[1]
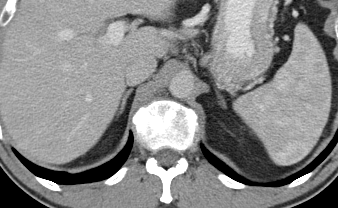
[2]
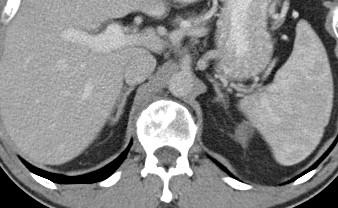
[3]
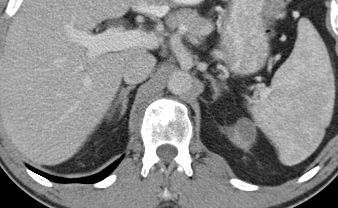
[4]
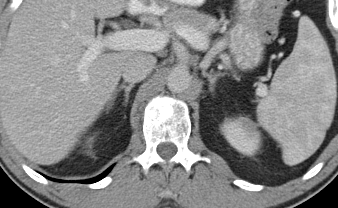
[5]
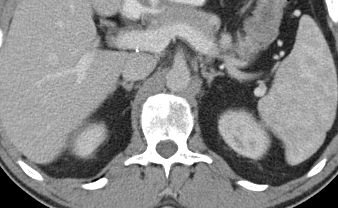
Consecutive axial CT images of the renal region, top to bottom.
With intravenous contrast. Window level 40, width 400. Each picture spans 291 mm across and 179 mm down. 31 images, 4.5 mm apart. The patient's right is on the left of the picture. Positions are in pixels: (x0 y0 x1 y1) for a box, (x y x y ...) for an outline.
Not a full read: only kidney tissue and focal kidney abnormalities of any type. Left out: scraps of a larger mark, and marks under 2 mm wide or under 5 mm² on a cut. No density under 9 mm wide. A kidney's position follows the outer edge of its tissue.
The left kidney comes into view on image 3. Right kidney: first seen on image 4. On image 3, left kidney outline (235 124 237 124 238 133 245 140 254 139 249 152 245 152 241 148 239 148 233 144 226 134 226 129). Abnormality of the left kidney, upper third, 20 mm, on images 2 to 4, widest on image 3 at (236 117 256 141); mean about 30 HU.
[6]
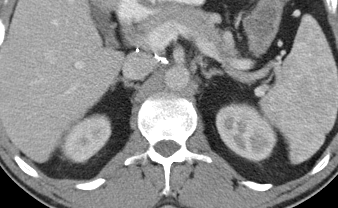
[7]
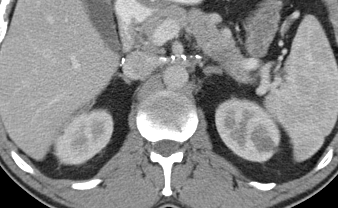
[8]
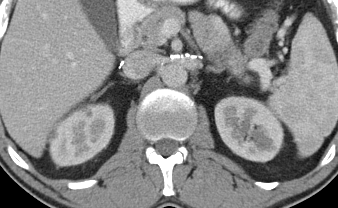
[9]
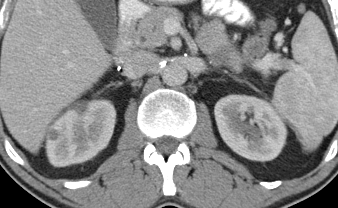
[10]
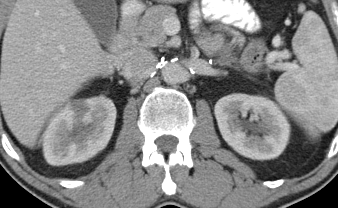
On image 8, right kidney outline (98 104 108 104 113 109 114 112 114 132 109 143 93 158 85 162 82 162 81 164 58 166 53 161 50 153 51 141 57 135 57 126 73 111 85 111 85 114 90 117 93 114 90 106 97 106) and left kidney (213 94 285 164). 12 mm abnormality of the right kidney, lateral upper third, seen from image 8 to 9; on image 9 it is at (45 126 60 141); average density 45 HU, hypodense to the adjacent parenchyma (105 HU). Abnormality of the right kidney, anterior part, at the junction of the middle third and upper third, 16 mm, seen from image 8 to 10; on image 9 it is at (69 100 90 115); about 30 HU inside, darker than the nearby kidney tissue (about 110 HU).
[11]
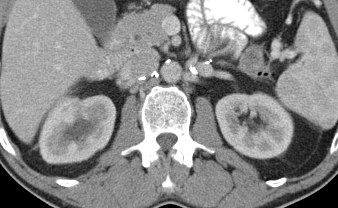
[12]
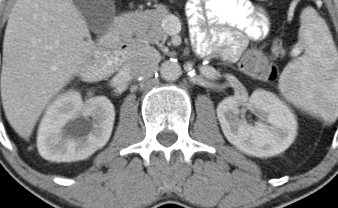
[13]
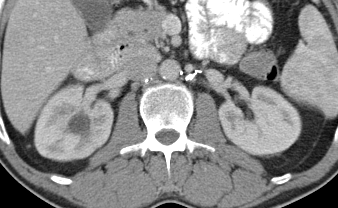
On image 13, right kidney (33 83 116 163) and left kidney (218 84 303 157).
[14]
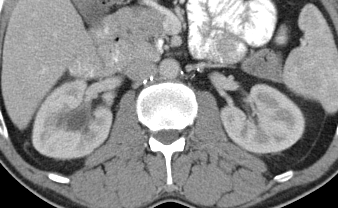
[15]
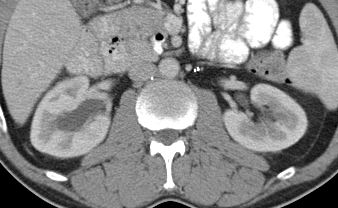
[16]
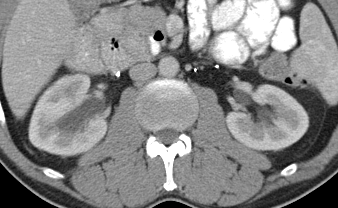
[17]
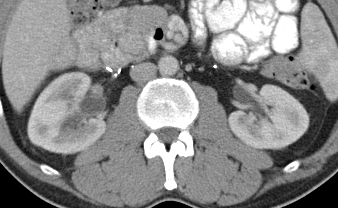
Image 15: right kidney (29 74 111 159) and left kidney (222 81 310 154). The right kidney shows an abnormality that goes on past image 17.
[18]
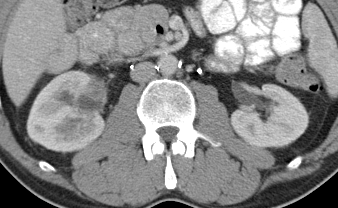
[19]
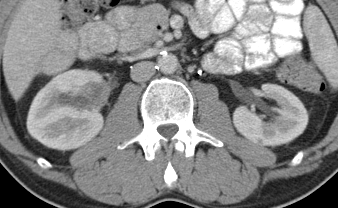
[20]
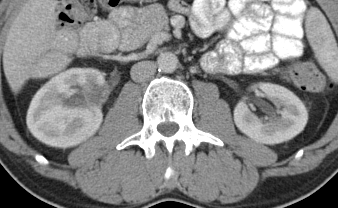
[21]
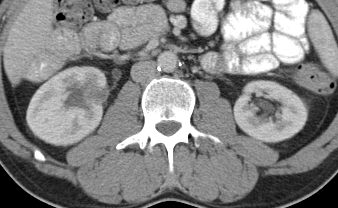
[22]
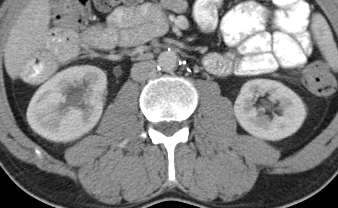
On image 22, right kidney (24 64 109 144) and left kidney (233 77 309 142). The right kidney has an abnormality of 17 mm, anteromedial part, at the junction of the lower third and middle third, seen from image 17 to 19; on image 18 it is at (86 78 105 98); average density 50 HU, darker than the nearby kidney tissue (about 90 HU). 6 mm abnormality of the left kidney, posteromedial middle third, on image 19 at (257 138 264 147).
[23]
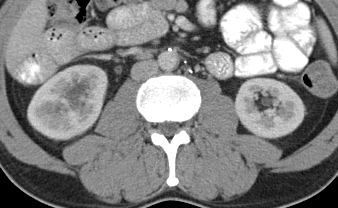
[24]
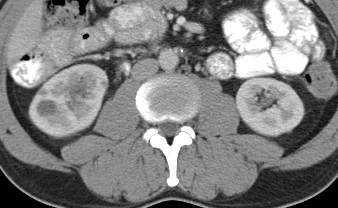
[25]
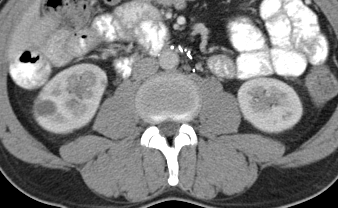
Image 24: right kidney (27 62 109 139) and left kidney (235 76 306 138). Abnormality of the right kidney, medial lower third, 7 mm, on images 24 to 25, widest on image 24 at (101 78 109 88). A further abnormality on the right goes on past image 25.
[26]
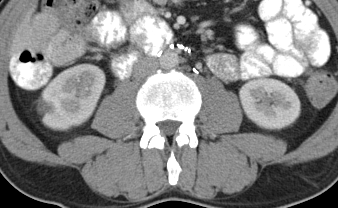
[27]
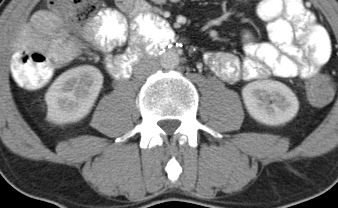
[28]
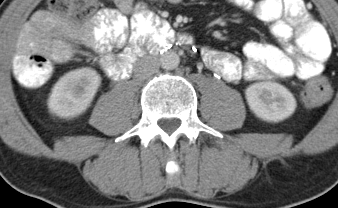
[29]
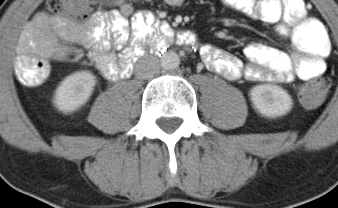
Image 27: right kidney (43 64 105 126) and left kidney (241 78 300 127). The right kidney has an abnormality of 16 mm, lateral lower third, seen from image 23 to 26; on image 25 it is at (35 99 56 117); attenuation near 25 HU, lower than the kidney tissue beside it (about 115 HU).
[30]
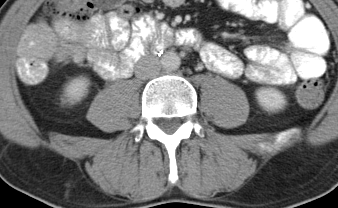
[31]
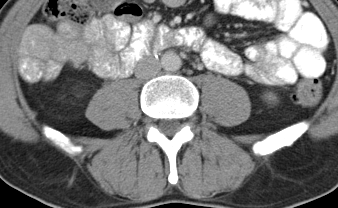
On image 30, right kidney (58 73 93 109) and left kidney (253 85 290 114). No abnormality is marked on images 30 to 31. Right kidney: last seen on image 30. The left kidney ends on image 31.
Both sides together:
Right kidney: about 13.5 cm long, about 280 mL of kidney tissue, five marked abnormalities seen on these images.
Left kidney: about 14 cm long, about 250 mL of kidney tissue, two marked abnormalities seen on these images.